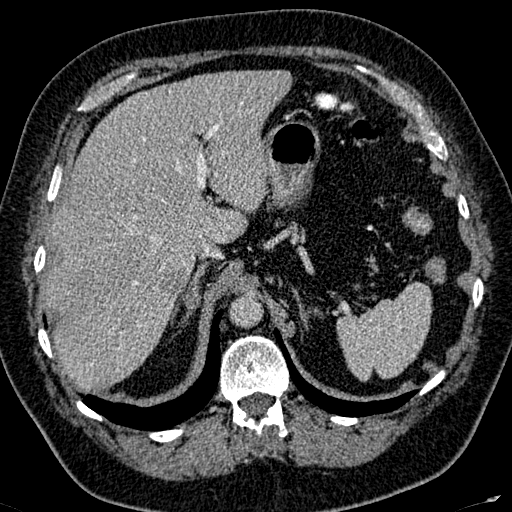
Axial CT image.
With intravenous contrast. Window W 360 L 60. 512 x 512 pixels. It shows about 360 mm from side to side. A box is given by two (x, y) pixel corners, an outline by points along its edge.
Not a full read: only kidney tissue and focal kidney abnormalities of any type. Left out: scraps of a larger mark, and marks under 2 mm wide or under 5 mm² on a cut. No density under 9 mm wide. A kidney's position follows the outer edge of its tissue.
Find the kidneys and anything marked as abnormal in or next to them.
No kidney is on this slice, which lies less than 3 cm above the level of the kidneys.